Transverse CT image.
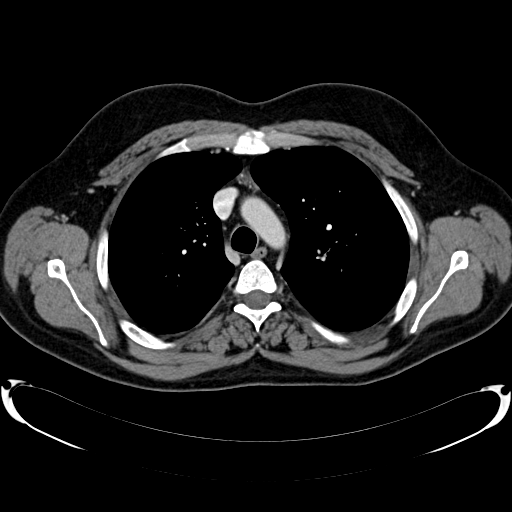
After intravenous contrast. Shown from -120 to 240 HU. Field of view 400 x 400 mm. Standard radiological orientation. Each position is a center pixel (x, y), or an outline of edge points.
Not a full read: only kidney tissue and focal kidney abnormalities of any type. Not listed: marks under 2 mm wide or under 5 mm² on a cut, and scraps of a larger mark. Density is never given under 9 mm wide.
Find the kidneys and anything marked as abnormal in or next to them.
No kidney is on this slice, which lies about 21 cm above the level of the kidneys.